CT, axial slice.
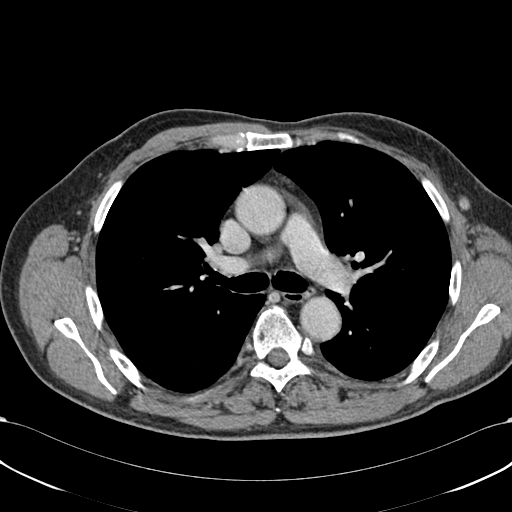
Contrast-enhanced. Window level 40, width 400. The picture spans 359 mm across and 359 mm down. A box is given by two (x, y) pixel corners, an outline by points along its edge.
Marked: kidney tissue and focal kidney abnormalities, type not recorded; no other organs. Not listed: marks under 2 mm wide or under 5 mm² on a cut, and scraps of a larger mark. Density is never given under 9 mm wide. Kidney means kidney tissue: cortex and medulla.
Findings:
No kidney is on this slice, which lies about 18 cm above the level of the kidneys.